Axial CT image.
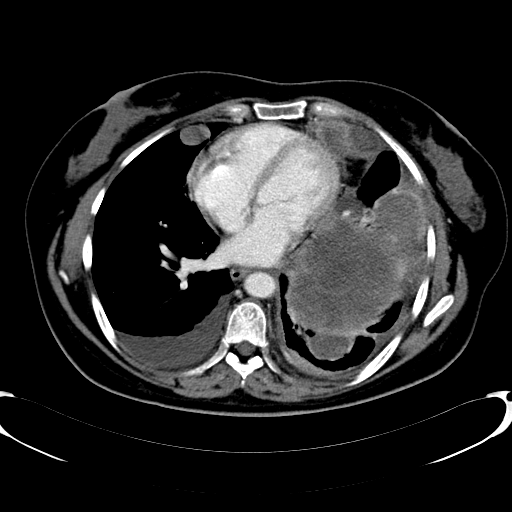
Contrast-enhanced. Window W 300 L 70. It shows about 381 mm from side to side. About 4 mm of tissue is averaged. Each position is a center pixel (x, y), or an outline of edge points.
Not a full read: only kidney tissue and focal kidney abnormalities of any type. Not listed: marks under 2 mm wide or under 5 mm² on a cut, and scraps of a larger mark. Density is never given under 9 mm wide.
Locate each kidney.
This slice is roughly 8 cm above the level of the kidneys and shows no kidney.
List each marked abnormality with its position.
None.